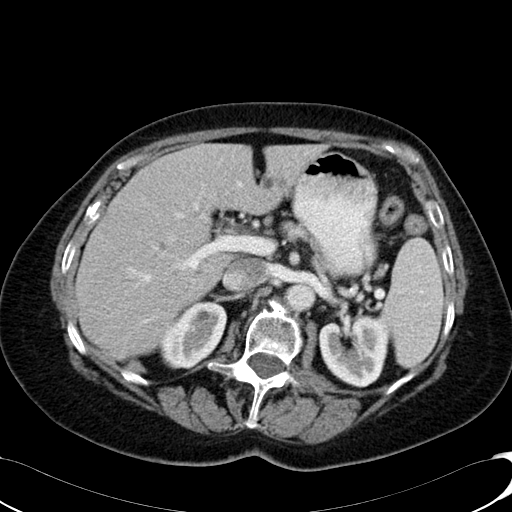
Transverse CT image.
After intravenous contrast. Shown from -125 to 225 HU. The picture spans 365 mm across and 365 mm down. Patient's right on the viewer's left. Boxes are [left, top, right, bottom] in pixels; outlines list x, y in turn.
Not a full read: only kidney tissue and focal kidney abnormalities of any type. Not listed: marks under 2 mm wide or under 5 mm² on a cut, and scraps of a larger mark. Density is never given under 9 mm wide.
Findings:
Right kidney tissue: outline [204, 303, 215, 303, 218, 306, 221, 306, 225, 311, 227, 320, 222, 338, 217, 343, 215, 349, 206, 358, 197, 363, 192, 368, 171, 366, 164, 358, 164, 335, 166, 334, 168, 328, 174, 323, 176, 323, 185, 311, 190, 309, 195, 304], at the level of its upper third. Left kidney tissue: outline [362, 317, 375, 318, 376, 320, 386, 325, 387, 346, 386, 356, 384, 357, 383, 368, 382, 372, 380, 373, 380, 376, 377, 378, 375, 382, 371, 383, 369, 386, 358, 387, 352, 386, 351, 384, 339, 379, 325, 365, 323, 356, 321, 355, 320, 331, 324, 325, 331, 323, 337, 324, 341, 335, 341, 339, 339, 341, 344, 345, 347, 351, 350, 351, 353, 347, 353, 323, 358, 318].
The right kidney has a focal lesion of 8 mm, anterior part, at [197, 311, 211, 322].
No focal abnormality is marked in the left kidney on this image.